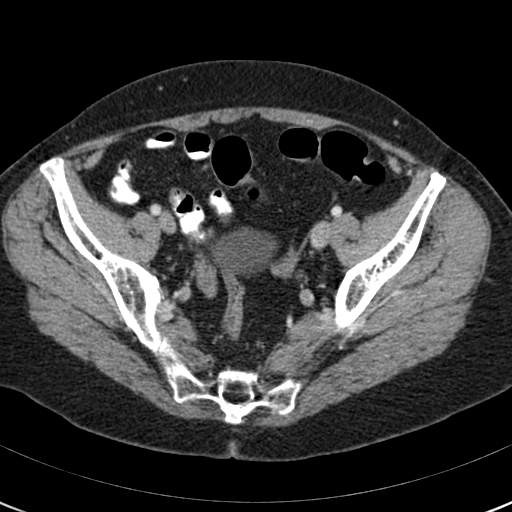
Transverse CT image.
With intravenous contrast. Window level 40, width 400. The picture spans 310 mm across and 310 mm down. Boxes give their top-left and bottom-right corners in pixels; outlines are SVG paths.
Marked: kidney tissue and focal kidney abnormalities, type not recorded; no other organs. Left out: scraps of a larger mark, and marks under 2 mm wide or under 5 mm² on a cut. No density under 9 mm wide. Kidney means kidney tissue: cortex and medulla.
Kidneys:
No kidney is on this slice, which lies about 14 cm below the level of the kidneys.